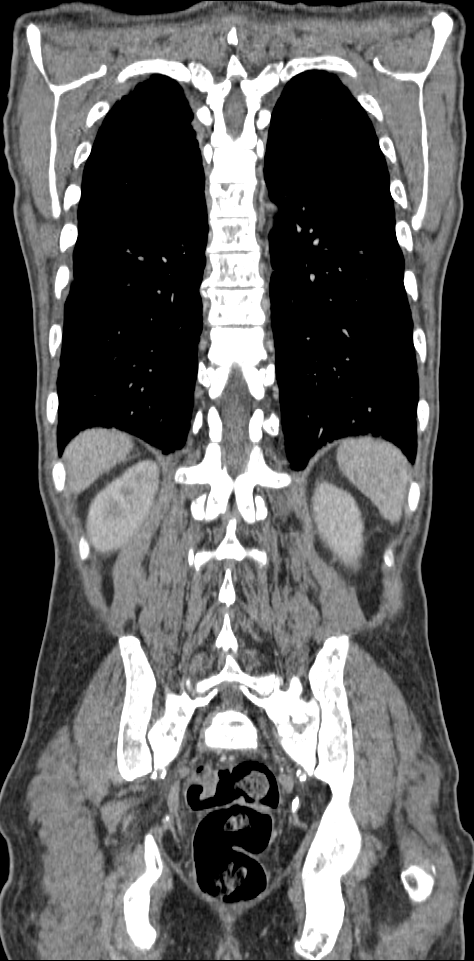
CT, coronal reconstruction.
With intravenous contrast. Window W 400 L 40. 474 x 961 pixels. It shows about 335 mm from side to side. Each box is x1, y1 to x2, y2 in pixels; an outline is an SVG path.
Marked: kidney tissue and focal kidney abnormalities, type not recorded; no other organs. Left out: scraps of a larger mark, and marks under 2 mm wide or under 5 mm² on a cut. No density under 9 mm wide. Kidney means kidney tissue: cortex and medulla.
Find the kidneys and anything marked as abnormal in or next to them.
Right kidney tissue: outline M149 459L154 460L159 465L158 488L151 501L150 517L140 526L128 541L125 543H120L112 552H100L96 545L93 543L92 538L86 528V524L88 522V511L91 503L98 497L100 492L106 486L109 485L120 475L125 473L134 464L141 460Z. Left kidney tissue: outline M323 482H331L339 490H342L346 492L349 496L354 497V502L360 510V514L362 516V533L365 538L364 547L361 549V568L359 569H348L339 562L337 557L333 553V549L329 545H327V543L322 538L319 528L314 521L313 509L311 506L312 497L315 495L317 484H321Z.
No focal abnormality is recorded in either kidney on this cut.